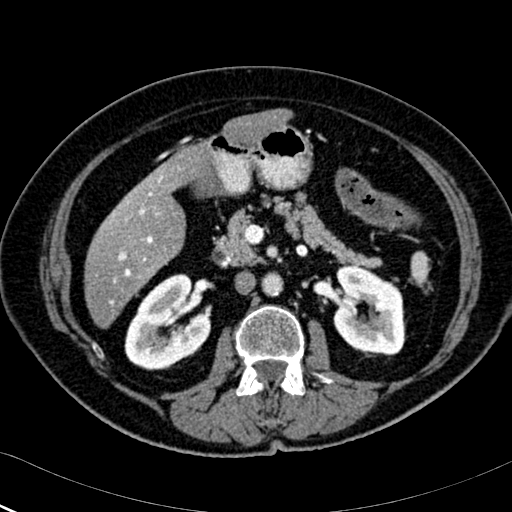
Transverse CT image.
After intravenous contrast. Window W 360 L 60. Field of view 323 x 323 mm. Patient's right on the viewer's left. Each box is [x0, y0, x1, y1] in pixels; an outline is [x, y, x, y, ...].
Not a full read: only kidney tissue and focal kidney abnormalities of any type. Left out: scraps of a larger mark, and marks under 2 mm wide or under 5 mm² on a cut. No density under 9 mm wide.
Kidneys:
Right kidney tissue: outline [179, 275, 189, 277, 187, 278, 191, 280, 191, 289, 186, 295, 180, 308, 177, 311, 173, 310, 171, 312, 172, 322, 170, 325, 161, 327, 159, 329, 158, 335, 160, 337, 165, 335, 169, 339, 171, 337, 172, 332, 177, 333, 181, 328, 184, 329, 191, 323, 190, 319, 196, 315, 205, 315, 209, 319, 209, 335, 192, 354, 184, 356, 166, 367, 144, 368, 144, 366, 137, 365, 132, 362, 127, 356, 125, 349, 127, 334, 129, 333, 131, 324, 138, 315, 143, 302, 153, 290, 166, 280], at the level of its mid portion. Left kidney tissue: outline [346, 268, 363, 270, 375, 276, 383, 282, 392, 285, 399, 292, 401, 296, 402, 319, 405, 334, 403, 345, 396, 353, 386, 354, 381, 352, 363, 351, 357, 349, 350, 344, 337, 329, 335, 316, 337, 312, 342, 309, 348, 309, 356, 318, 356, 321, 359, 323, 369, 323, 371, 321, 369, 315, 370, 306, 366, 301, 363, 299, 357, 300, 354, 297, 348, 295, 342, 286, 339, 271].
No focal abnormality is recorded in either kidney on this cut.